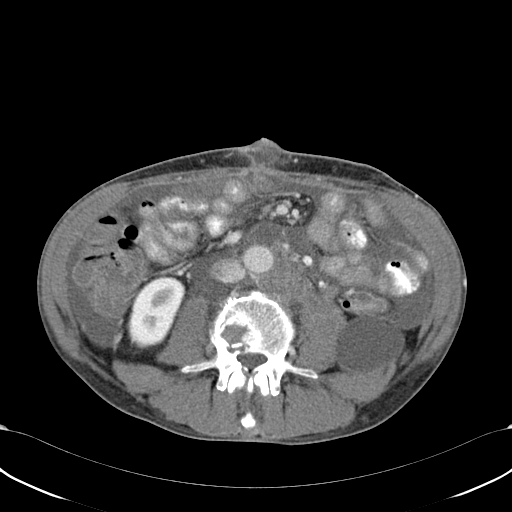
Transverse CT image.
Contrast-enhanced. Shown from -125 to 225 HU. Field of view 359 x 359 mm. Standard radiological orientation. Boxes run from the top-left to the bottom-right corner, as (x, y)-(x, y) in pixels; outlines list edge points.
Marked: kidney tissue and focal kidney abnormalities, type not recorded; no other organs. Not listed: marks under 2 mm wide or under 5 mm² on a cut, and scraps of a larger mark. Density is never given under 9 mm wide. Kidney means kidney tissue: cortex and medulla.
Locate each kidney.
Right kidney (129, 276)-(186, 349); the slice crosses its lower third. No left kidney on this image.
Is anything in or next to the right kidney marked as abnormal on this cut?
No. No abnormality is recorded in the right kidney on this cut.
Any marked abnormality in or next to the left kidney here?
No.